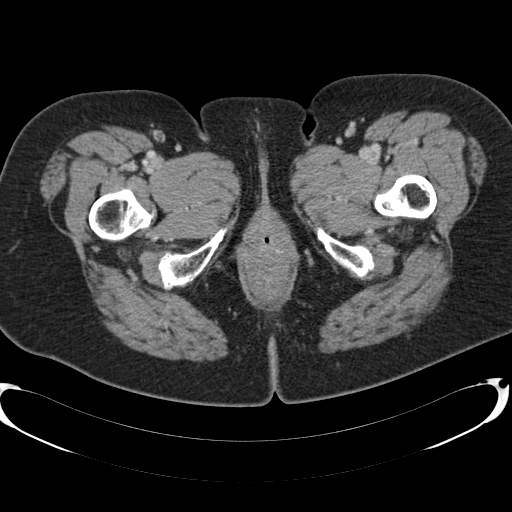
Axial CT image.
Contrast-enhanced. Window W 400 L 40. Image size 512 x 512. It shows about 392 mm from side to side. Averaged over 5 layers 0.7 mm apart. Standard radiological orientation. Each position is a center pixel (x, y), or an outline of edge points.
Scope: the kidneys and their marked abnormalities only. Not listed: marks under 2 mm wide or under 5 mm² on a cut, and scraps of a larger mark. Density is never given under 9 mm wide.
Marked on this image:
The slice lies below the level of the kidneys, by roughly 21 cm; no kidney tissue is cut.